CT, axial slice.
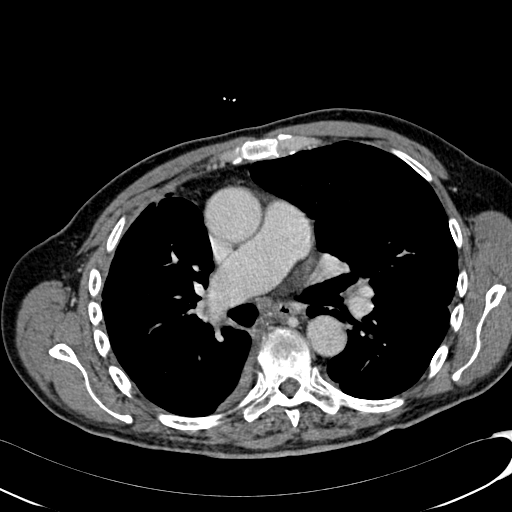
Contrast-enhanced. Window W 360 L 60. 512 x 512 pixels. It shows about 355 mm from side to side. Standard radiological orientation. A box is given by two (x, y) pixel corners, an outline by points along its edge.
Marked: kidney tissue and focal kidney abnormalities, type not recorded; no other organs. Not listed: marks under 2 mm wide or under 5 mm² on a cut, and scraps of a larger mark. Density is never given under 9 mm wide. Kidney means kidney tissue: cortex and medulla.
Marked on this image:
No kidney is on this slice, which lies about 14 cm above the level of the kidneys.